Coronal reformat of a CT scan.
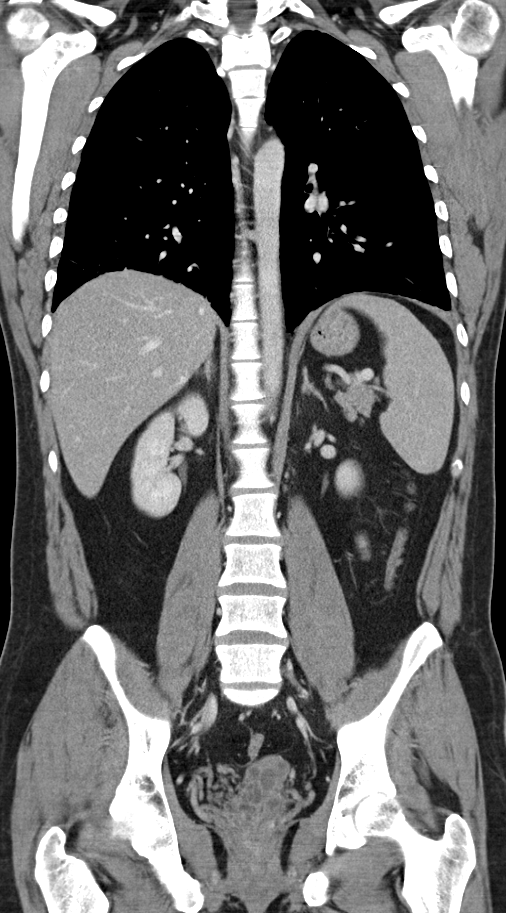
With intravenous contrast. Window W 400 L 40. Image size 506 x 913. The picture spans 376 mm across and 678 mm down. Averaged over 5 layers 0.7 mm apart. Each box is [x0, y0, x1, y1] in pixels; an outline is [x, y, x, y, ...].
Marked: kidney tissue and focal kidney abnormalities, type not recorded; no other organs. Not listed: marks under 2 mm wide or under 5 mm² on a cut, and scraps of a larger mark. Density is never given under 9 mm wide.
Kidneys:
Right kidney tissue: in two parts, outline [166, 410, 175, 411, 174, 435, 167, 462, 167, 466, 171, 472, 180, 479, 181, 494, 174, 508, 169, 513, 160, 517, 155, 517, 142, 511, 133, 500, 132, 472, 135, 452, 140, 438, 150, 423, 158, 415] and outline [193, 394, 198, 396, 202, 400, 206, 406, 206, 410, 209, 418, 206, 429, 201, 434, 188, 433, 187, 432, 188, 426, 187, 422, 185, 418, 179, 414, 179, 404, 187, 396]. The left renal parenchyma is at [334, 459, 362, 497].
No lesion is recorded in either kidney on this cut.